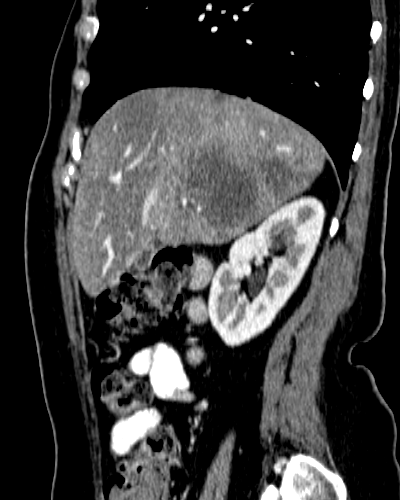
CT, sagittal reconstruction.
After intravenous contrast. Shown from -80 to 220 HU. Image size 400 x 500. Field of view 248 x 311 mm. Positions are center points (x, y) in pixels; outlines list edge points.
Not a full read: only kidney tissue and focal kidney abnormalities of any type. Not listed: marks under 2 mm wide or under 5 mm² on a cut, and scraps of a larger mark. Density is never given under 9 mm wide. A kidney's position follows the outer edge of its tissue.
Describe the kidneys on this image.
Right kidney tissue: outline (298, 198) (315, 198) (322, 204) (322, 207) (325, 211) (323, 234) (320, 238) (320, 243) (312, 255) (311, 263) (304, 274) (304, 278) (298, 284) (291, 297) (276, 314) (267, 328) (251, 340) (246, 341) (244, 343) (240, 343) (238, 345) (228, 345) (213, 327) (209, 316) (208, 302) (214, 275) (222, 263) (227, 263) (229, 261) (228, 257) (231, 252) (230, 249) (234, 242) (240, 237) (245, 237) (249, 234) (253, 234) (256, 229) (265, 222) (271, 215) (285, 205).
No focal abnormality is marked in the right kidney on this image.